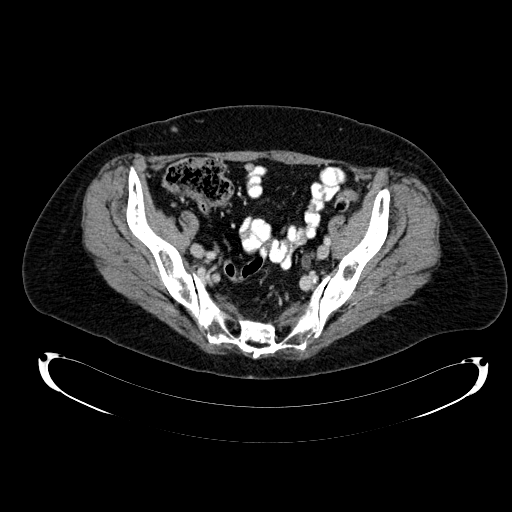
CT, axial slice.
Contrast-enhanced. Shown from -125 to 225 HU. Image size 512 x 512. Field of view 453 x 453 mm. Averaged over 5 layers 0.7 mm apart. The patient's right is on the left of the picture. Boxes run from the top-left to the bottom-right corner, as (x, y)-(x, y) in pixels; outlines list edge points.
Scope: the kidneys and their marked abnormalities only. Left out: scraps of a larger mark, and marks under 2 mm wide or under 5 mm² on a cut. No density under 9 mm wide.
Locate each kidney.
The slice lies below the level of the kidneys, by about 9 cm; no kidney tissue is cut.
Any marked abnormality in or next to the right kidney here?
No.
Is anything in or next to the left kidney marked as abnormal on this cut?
No.